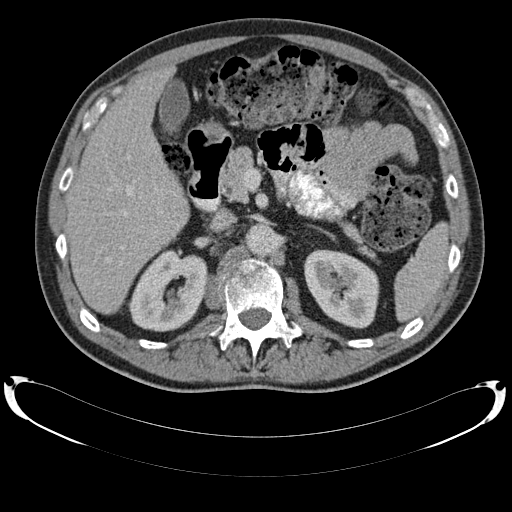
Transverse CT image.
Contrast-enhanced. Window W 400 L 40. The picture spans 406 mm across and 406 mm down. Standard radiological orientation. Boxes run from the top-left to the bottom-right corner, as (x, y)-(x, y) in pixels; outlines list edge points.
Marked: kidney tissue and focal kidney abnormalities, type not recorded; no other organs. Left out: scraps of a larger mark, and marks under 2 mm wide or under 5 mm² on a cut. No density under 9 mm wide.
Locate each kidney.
Right kidney (128, 249)-(210, 334). The left renal parenchyma is at (303, 248)-(380, 331).
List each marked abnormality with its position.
No focal abnormality is marked in either kidney on this image.